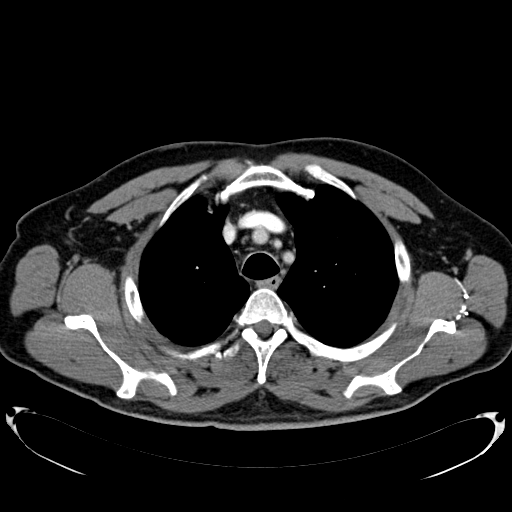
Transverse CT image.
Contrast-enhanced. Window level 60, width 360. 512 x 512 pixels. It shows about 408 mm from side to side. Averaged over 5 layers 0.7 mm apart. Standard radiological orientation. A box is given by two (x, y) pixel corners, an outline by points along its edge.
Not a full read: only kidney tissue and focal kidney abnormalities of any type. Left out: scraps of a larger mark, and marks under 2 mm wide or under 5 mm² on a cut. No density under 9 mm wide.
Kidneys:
The slice lies above the level of the kidneys, by roughly 26 cm; no kidney tissue is cut.